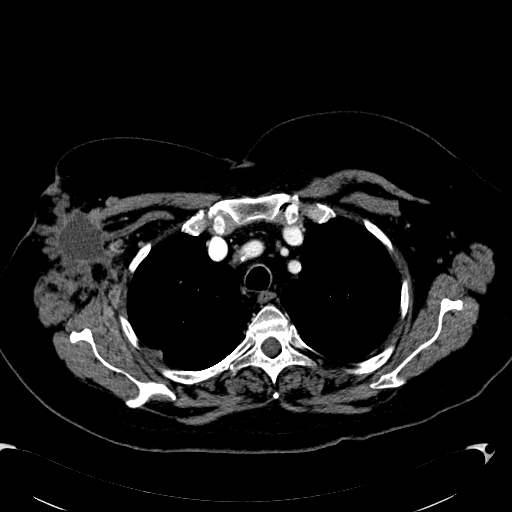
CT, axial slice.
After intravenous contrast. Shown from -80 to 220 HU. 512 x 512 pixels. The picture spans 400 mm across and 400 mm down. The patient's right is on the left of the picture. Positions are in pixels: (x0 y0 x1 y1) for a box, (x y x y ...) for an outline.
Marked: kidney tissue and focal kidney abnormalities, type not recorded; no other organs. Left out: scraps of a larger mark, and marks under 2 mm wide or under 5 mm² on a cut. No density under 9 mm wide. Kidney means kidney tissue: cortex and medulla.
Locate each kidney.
This slice is roughly 20 cm above the level of the kidneys and shows no kidney.
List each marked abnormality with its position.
None.